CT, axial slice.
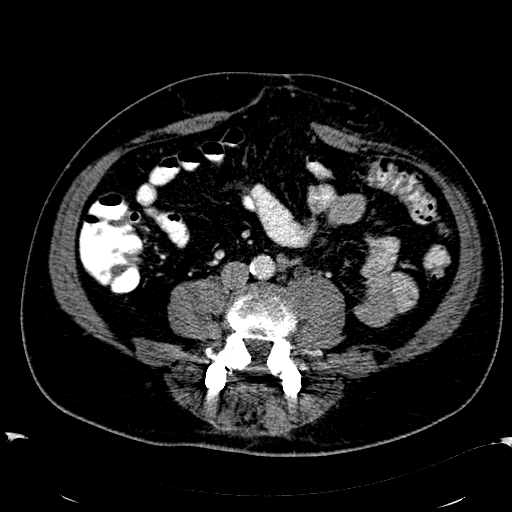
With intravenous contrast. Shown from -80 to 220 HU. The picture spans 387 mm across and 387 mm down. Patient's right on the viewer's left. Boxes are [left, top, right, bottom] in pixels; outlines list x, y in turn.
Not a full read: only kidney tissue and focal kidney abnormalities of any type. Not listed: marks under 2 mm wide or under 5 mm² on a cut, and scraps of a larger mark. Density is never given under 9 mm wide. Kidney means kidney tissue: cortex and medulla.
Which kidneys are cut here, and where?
The slice lies below the level of the kidneys, by roughly 3 cm; no kidney tissue is cut.
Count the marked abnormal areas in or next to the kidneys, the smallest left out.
None.